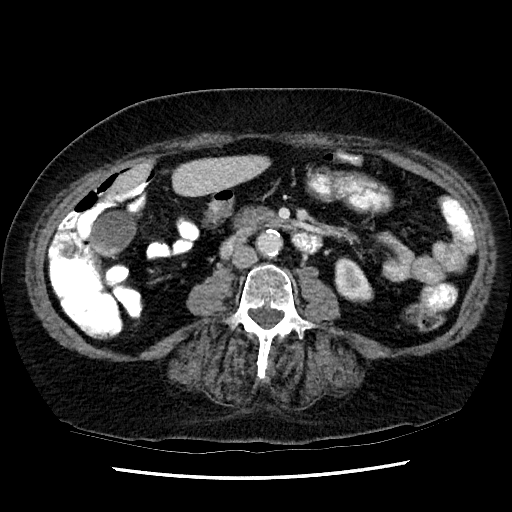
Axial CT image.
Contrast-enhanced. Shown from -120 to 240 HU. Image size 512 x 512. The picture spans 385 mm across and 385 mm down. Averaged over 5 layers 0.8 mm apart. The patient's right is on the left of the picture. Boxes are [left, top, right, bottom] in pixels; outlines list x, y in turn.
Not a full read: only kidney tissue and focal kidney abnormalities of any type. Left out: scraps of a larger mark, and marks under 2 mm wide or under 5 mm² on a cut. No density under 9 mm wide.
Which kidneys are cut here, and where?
The right kidney ends at about this level. Left kidney tissue: outline [343, 259, 348, 259, 355, 262, 363, 271, 371, 288, 372, 295, 369, 300, 351, 301, 343, 297, 339, 293, 335, 282, 335, 267, 337, 263], cut through its lower third.
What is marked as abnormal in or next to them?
No focal lesion is recorded in the left kidney on this cut.